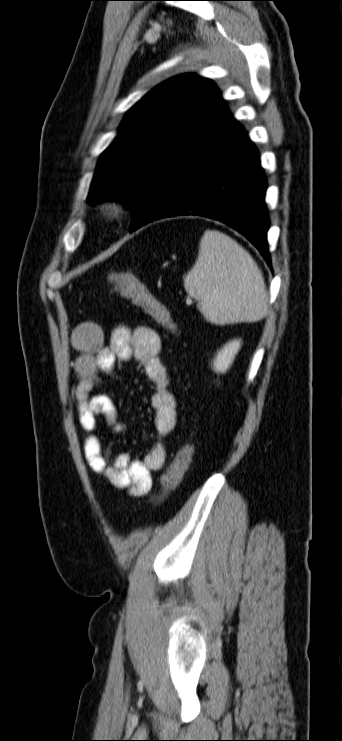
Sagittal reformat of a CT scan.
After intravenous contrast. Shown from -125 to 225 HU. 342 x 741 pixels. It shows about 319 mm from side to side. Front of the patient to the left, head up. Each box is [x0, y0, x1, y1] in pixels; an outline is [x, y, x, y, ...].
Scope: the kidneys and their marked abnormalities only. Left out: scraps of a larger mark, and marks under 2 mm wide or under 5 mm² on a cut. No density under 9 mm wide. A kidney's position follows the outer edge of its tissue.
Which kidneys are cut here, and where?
The left renal parenchyma is at [211, 339, 242, 373].
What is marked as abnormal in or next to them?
No abnormality is recorded in the left kidney on this cut.